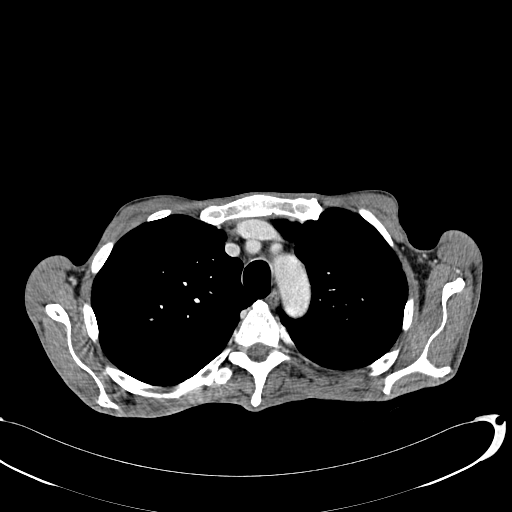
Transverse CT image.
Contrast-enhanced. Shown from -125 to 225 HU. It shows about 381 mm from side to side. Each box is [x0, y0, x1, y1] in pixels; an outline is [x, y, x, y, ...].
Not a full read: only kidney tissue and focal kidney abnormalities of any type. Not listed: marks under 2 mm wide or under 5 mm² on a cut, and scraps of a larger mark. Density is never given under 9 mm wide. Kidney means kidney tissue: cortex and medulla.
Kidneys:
No kidney is on this slice, which lies roughly 26 cm above the level of the kidney.